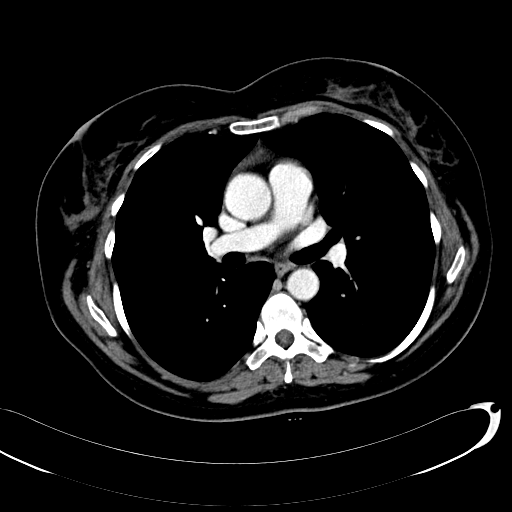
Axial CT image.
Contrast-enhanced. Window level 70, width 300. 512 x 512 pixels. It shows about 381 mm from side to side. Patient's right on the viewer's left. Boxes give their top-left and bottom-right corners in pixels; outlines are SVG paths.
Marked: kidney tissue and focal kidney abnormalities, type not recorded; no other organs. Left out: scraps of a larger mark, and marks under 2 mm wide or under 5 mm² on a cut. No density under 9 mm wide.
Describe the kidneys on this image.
The slice lies above the level of the kidneys, by roughly 15 cm; no kidney tissue is cut.